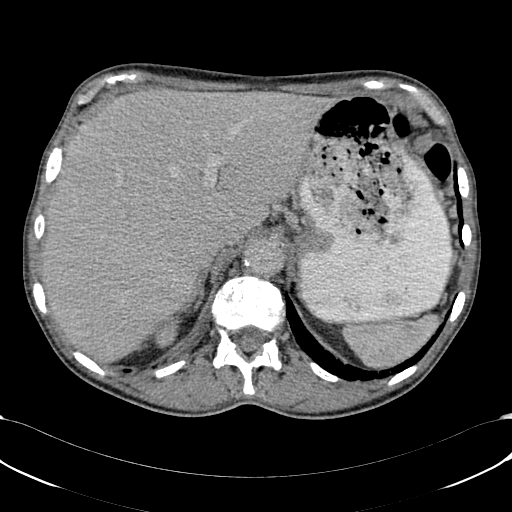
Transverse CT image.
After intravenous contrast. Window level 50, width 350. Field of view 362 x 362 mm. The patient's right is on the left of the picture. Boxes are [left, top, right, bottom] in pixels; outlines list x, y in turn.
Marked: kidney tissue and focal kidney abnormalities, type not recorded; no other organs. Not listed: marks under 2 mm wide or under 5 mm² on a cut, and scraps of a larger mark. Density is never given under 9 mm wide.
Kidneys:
Right kidney [152, 320, 180, 351], cut through its upper pole. The left kidney is not seen on this cut.
The right kidney shows no marked focal lesion here.